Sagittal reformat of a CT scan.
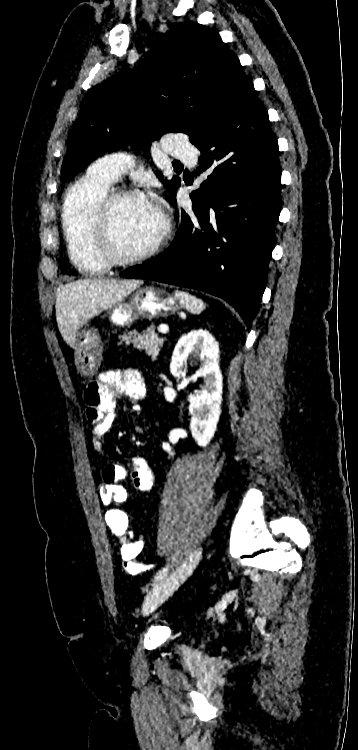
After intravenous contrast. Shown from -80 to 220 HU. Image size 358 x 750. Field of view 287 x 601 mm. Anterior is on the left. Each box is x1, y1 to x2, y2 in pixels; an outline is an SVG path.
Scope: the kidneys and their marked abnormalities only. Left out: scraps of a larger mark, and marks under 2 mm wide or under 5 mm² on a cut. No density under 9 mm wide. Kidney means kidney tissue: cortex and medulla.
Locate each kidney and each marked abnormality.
Left kidney x1=168 y1=328 x2=225 y2=447.
The left kidney shows no marked abnormality here.